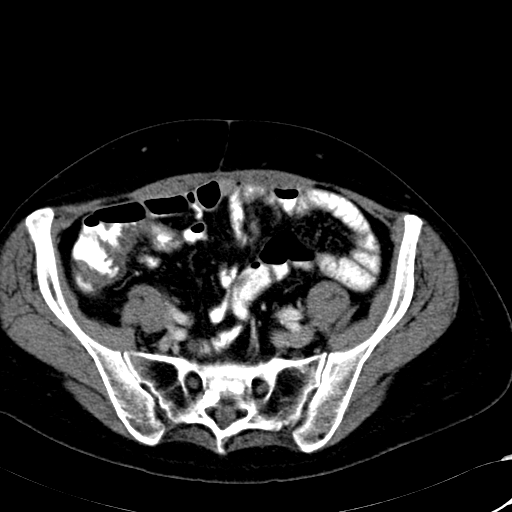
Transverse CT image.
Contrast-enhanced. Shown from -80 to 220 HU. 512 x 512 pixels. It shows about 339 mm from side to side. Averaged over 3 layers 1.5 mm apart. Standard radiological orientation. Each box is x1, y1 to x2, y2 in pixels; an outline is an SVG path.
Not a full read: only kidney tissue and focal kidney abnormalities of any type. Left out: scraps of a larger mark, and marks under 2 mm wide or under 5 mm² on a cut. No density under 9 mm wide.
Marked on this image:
The slice lies below the level of the kidney, by roughly 8 cm; no kidney tissue is cut.